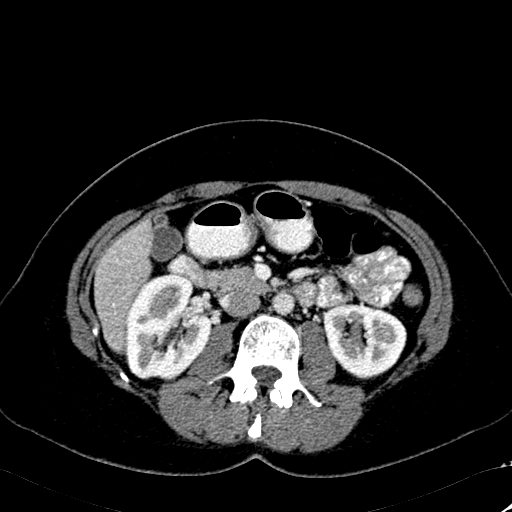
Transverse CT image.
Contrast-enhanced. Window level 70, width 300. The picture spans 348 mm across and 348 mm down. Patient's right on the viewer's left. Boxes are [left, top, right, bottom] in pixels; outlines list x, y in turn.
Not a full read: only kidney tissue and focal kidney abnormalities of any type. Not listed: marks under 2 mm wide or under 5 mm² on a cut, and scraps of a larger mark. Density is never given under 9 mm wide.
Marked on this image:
Right kidney tissue: outline [169, 275, 185, 277, 191, 281, 193, 289, 188, 299, 187, 306, 192, 313, 205, 315, 209, 317, 211, 321, 211, 330, 208, 343, 191, 366, 178, 376, 171, 379, 162, 379, 157, 376, 152, 376, 145, 379, 139, 378, 130, 371, 127, 363, 126, 334, 128, 316, 132, 304, 146, 284, 157, 277]. Left kidney tissue: outline [348, 305, 367, 306, 371, 309, 376, 309, 388, 313, 398, 319, 407, 331, 406, 341, 400, 357, 387, 371, 379, 375, 373, 375, 370, 377, 355, 376, 347, 372, 332, 353, 328, 342, 327, 330, 325, 328, 324, 313, 326, 315, 331, 309], at the level of its lower pole.
No focal abnormality is marked in either kidney on this image.